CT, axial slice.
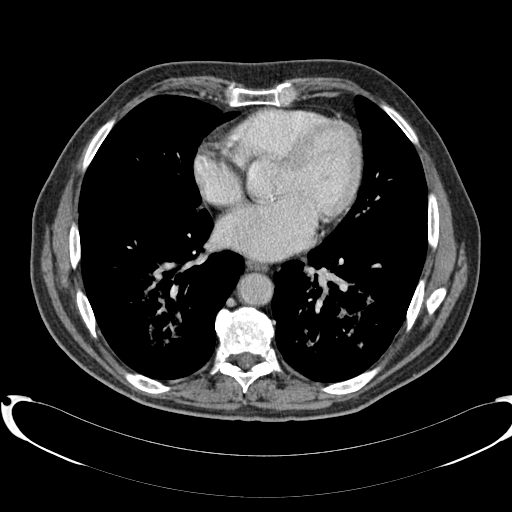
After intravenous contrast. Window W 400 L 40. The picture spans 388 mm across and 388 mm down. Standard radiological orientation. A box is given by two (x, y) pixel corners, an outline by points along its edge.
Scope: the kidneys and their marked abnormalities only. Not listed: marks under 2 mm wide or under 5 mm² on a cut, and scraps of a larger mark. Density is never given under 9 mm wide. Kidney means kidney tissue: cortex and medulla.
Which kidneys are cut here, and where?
The slice lies above the level of the kidneys, by roughly 13 cm; no kidney tissue is cut.
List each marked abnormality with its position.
None.